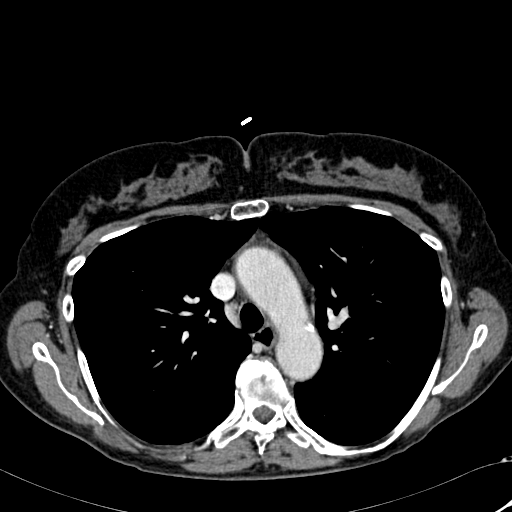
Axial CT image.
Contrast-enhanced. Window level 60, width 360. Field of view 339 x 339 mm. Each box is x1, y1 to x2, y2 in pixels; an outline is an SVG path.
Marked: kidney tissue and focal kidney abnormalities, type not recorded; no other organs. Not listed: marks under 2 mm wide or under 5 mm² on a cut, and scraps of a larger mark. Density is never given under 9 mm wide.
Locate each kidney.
The slice lies above the level of the kidney, by roughly 17 cm; no kidney tissue is cut.
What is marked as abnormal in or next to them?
None.